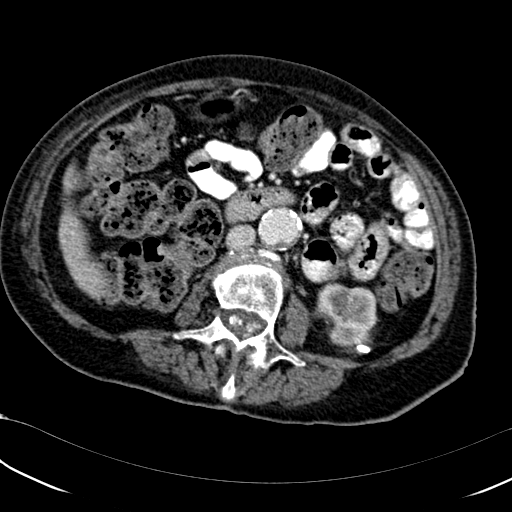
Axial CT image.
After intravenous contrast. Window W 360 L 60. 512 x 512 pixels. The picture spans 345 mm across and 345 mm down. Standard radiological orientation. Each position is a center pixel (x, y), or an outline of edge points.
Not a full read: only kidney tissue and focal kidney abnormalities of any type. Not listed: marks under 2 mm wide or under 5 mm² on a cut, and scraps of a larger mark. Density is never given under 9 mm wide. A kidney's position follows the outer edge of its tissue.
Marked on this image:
No right kidney on this image. Left kidney tissue: outline (332, 283) (333, 285) (334, 283) (337, 283) (338, 285) (343, 285) (343, 288) (339, 288) (333, 291) (329, 296) (329, 299) (335, 309) (334, 311) (338, 314) (344, 313) (348, 309) (348, 299) (350, 296) (350, 294) (347, 289) (348, 288) (367, 288) (374, 294) (375, 311) (377, 313) (377, 319) (375, 324) (369, 328) (368, 334) (364, 341) (358, 346) (349, 347) (337, 345) (332, 341) (333, 330) (338, 321) (336, 318) (332, 318) (331, 316) (326, 315) (319, 309) (319, 294) (326, 285) (330, 285), cut through its lower pole.
- 18 mm focal lesion of the left kidney, anteromedial part, at center (339, 301); attenuation near 35 HU, lower than the kidney tissue beside it (about 110 HU).